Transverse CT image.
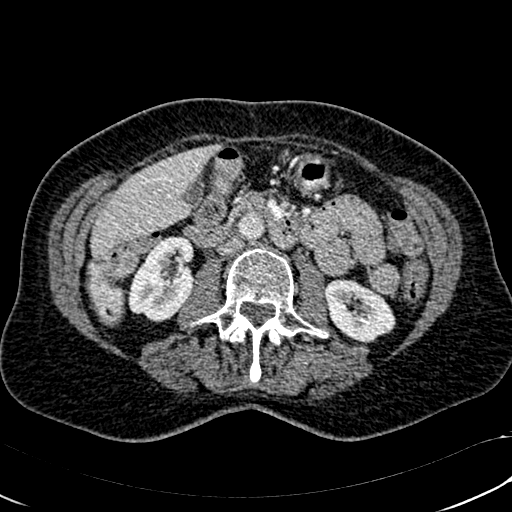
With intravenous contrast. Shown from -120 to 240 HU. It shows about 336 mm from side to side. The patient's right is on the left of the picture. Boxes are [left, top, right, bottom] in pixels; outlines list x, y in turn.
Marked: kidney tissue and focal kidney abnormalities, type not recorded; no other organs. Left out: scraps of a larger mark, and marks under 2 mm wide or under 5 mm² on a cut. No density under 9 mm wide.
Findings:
Right kidney tissue: [126, 235, 196, 324]. Left kidney tissue: [324, 278, 397, 344].
No focal abnormality is marked in either kidney on this image.